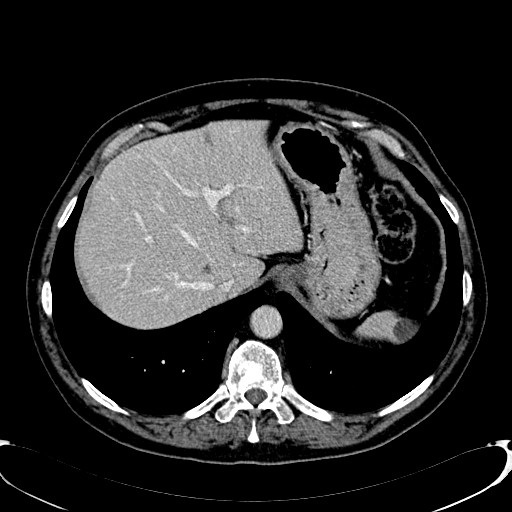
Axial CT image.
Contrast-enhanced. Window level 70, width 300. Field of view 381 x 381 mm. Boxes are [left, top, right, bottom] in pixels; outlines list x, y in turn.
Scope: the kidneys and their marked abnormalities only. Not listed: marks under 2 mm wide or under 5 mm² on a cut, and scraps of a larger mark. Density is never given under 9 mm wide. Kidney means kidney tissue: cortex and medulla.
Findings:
This slice is about 5 cm above the level of the kidneys and shows no kidney.